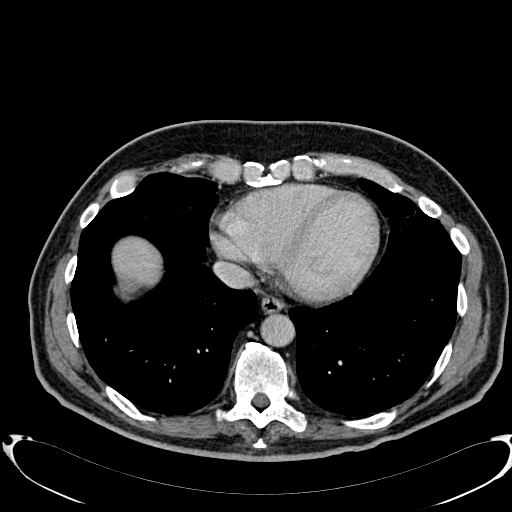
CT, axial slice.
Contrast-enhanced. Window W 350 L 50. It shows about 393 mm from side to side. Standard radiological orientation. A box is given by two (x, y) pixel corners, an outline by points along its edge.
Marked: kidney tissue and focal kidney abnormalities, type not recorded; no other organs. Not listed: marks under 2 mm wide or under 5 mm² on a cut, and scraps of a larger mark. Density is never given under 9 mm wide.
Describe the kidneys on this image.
The slice lies above the level of the kidneys, by about 9 cm; no kidney tissue is cut.